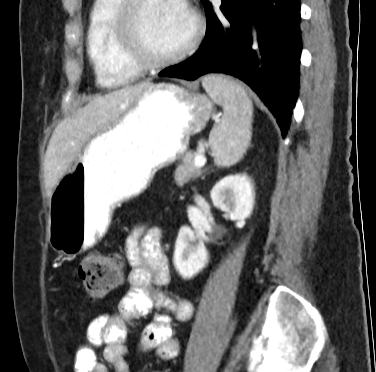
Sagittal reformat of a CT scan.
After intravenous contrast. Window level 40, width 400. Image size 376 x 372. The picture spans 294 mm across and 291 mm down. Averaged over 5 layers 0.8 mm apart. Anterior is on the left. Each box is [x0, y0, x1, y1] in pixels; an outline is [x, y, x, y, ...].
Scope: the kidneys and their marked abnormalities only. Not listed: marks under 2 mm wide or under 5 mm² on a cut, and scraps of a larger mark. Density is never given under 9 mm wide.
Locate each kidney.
Left kidney tissue: in two parts, outline [185, 226, 192, 228, 197, 240, 203, 244, 207, 250, 207, 262, 198, 272, 188, 277, 183, 276, 174, 265, 175, 240, 182, 228] and outline [233, 175, 246, 176, 249, 179, 253, 188, 253, 205, 251, 213, 245, 220, 230, 220, 227, 217, 226, 213, 221, 211, 213, 203, 210, 195, 214, 186, 218, 182, 226, 177].
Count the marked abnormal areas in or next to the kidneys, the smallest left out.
None.
The left kidney shows no marked abnormality here.